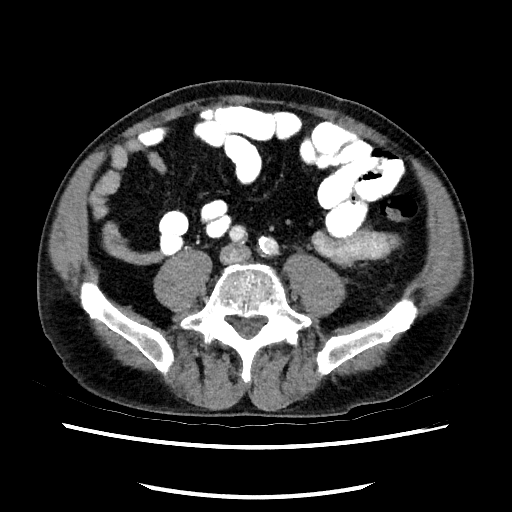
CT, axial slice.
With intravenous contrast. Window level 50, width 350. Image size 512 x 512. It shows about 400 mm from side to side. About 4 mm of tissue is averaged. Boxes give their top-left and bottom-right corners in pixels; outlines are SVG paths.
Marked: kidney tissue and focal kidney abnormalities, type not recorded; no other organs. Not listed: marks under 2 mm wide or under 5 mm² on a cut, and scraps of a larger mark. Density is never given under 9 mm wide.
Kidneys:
This slice is roughly 4 cm below the level of the kidneys and shows no kidney.